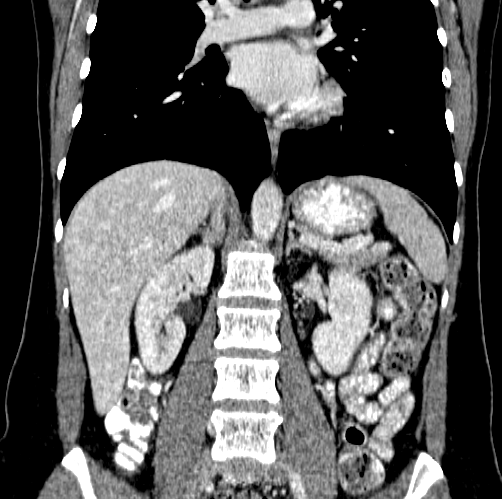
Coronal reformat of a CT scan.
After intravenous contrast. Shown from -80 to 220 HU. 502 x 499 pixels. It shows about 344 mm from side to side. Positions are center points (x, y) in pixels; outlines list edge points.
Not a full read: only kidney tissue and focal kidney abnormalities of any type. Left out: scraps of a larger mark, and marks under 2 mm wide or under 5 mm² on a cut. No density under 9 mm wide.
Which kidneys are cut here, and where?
Right kidney tissue: outline (196, 247) (210, 247) (213, 252) (214, 264) (212, 266) (211, 277) (209, 279) (208, 286) (205, 289) (200, 289) (198, 287) (188, 287) (184, 284) (182, 286) (182, 290) (178, 293) (178, 294) (184, 295) (188, 299) (182, 300) (179, 303) (176, 307) (176, 313) (182, 318) (185, 324) (185, 339) (180, 347) (179, 354) (176, 356) (176, 359) (171, 367) (163, 374) (151, 374) (146, 370) (139, 358) (139, 342) (138, 334) (136, 332) (136, 307) (138, 305) (138, 300) (151, 278) (159, 269) (163, 267) (163, 265) (165, 265) (177, 256) (184, 254). Left kidney tissue: outline (331, 271) (348, 271) (350, 273) (355, 274) (366, 284) (371, 295) (370, 328) (368, 332) (365, 334) (365, 337) (361, 345) (354, 353) (354, 356) (351, 360) (349, 367) (339, 376) (330, 376) (327, 374) (320, 365) (313, 350) (314, 331) (320, 324) (323, 324) (330, 320) (330, 316) (327, 312) (327, 298) (330, 292) (329, 272).
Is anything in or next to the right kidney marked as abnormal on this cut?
No. No abnormality is recorded in the right kidney on this cut.
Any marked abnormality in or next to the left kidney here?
No. No focal abnormality is marked in the left kidney on this image.